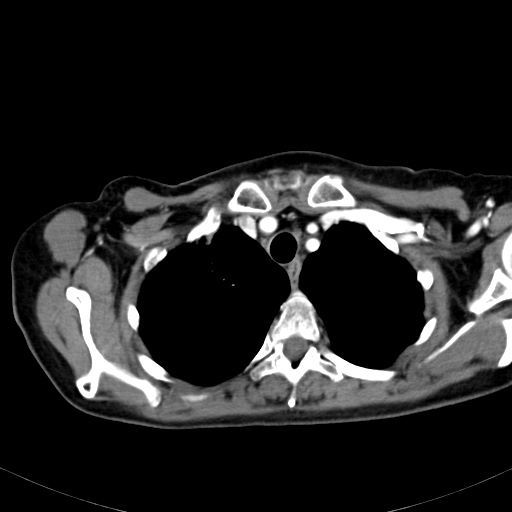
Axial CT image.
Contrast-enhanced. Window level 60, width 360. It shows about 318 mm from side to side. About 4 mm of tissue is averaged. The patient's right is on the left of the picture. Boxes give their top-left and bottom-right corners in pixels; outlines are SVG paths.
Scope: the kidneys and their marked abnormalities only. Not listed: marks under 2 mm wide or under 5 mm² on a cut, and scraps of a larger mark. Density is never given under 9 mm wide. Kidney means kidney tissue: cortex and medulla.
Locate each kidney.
This slice is roughly 21 cm above the level of the kidneys and shows no kidney.
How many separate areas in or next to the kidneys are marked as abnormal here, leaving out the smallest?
None.